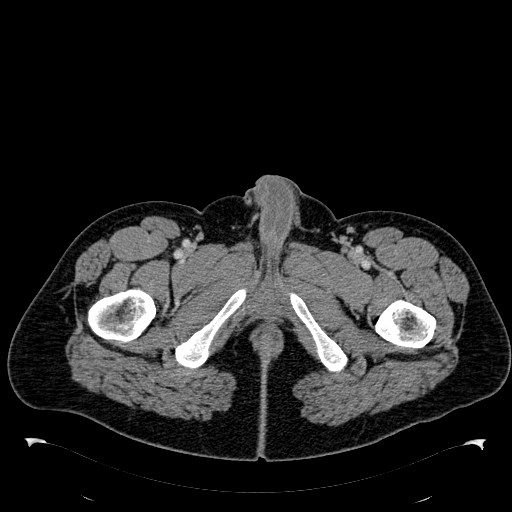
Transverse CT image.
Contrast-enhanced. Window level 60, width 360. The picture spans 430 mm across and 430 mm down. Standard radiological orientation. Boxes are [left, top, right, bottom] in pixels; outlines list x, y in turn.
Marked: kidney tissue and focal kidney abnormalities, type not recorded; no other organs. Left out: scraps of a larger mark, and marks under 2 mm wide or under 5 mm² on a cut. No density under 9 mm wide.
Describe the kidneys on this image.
This slice is roughly 26 cm below the level of the kidneys and shows no kidney.